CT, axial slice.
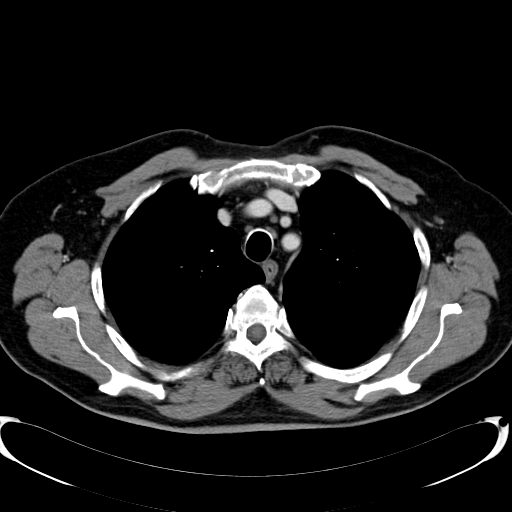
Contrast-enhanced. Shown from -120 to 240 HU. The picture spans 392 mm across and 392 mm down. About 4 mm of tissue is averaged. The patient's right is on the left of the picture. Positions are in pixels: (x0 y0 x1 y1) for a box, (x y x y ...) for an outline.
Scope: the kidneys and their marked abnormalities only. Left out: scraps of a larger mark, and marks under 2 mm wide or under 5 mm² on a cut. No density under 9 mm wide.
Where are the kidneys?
No kidney is on this slice, which lies about 21 cm above the level of the kidneys.
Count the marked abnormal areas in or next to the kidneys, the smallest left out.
None.